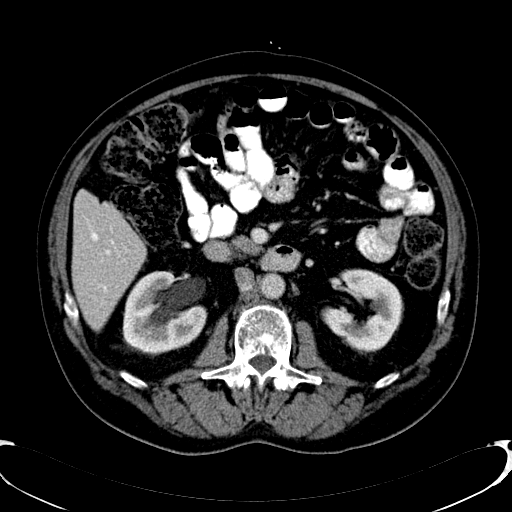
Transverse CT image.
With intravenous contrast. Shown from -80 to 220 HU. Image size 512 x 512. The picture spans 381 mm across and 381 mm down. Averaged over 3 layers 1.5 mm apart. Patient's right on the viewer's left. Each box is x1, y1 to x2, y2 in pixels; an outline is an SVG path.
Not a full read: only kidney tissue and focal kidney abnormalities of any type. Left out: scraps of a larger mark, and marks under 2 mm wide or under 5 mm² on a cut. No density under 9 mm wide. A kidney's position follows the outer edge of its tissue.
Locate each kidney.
Right kidney tissue: x1=121 y1=269 x2=208 y2=355; the slice crosses its middle third. The left renal parenchyma is at x1=322 y1=268 x2=405 y2=353, cut through its middle third.
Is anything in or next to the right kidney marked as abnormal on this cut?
No. No abnormality is recorded in the right kidney on this cut.
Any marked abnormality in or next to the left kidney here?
No. The left kidney shows no marked abnormality here.